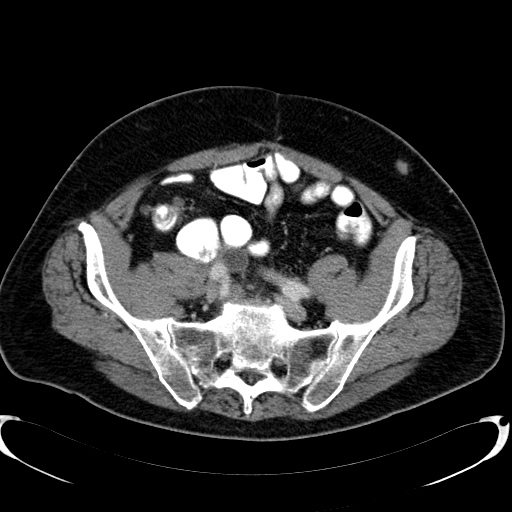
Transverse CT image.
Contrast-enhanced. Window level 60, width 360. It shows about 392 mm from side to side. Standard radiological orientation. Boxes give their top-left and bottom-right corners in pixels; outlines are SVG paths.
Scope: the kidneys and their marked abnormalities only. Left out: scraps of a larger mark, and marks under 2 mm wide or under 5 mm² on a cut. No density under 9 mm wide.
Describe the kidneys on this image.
This slice is roughly 6 cm below the level of the kidneys and shows no kidney.